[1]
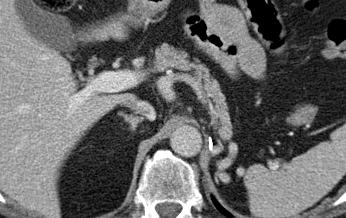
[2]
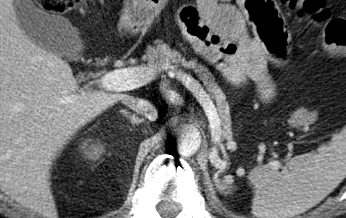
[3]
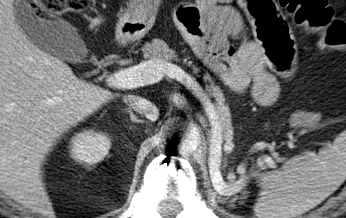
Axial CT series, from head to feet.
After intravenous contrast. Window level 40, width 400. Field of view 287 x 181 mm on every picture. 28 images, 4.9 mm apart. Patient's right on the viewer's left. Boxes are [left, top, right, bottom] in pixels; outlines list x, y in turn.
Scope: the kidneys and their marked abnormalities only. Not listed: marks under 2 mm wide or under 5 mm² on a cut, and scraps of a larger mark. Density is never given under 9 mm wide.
The right kidney comes into view on image 2. Image 3: right kidney [70, 130, 111, 164]. Images 1 to 3: no focal lesion recorded.
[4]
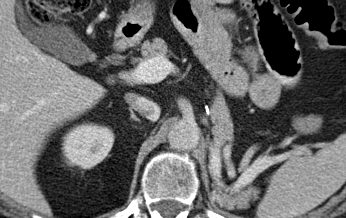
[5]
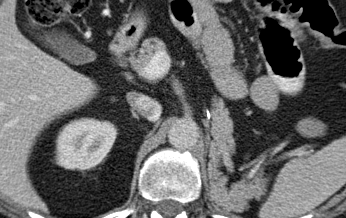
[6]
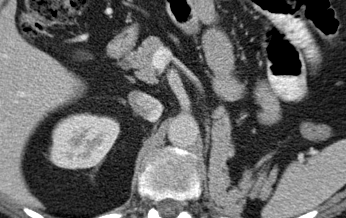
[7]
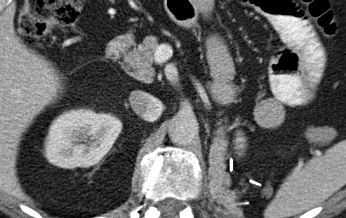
On image 4, right kidney [62, 123, 115, 171]. No focal lesion is marked on images 4 to 7.
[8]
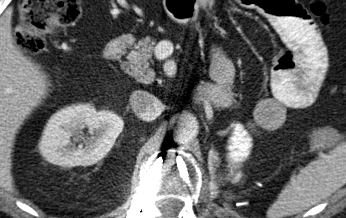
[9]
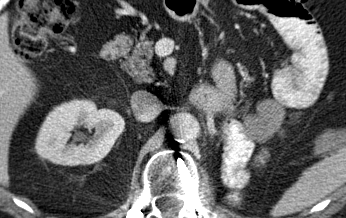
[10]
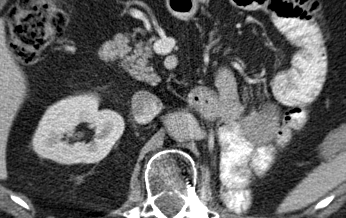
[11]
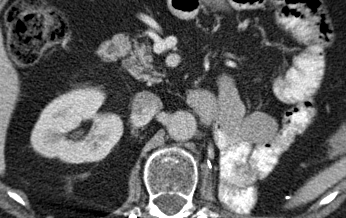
On image 11, right kidney [29, 87, 125, 165]. Images 8 to 11: no focal lesion recorded.
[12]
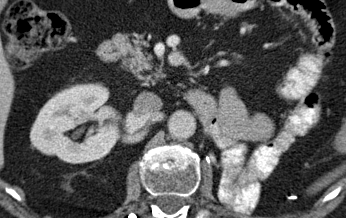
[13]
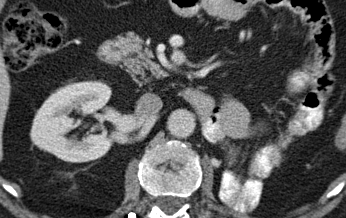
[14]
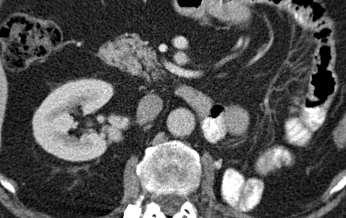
Image 13: right kidney [30, 81, 112, 164]. Images 12 to 14: no focal lesion recorded.
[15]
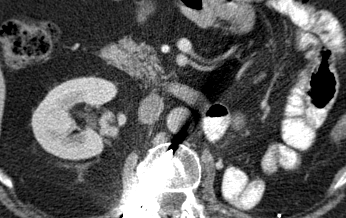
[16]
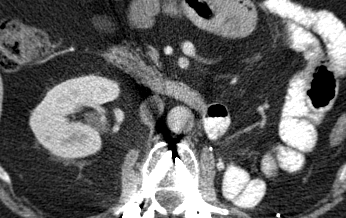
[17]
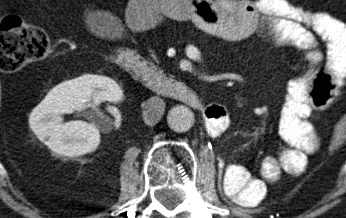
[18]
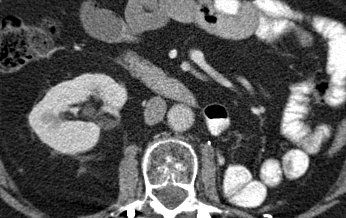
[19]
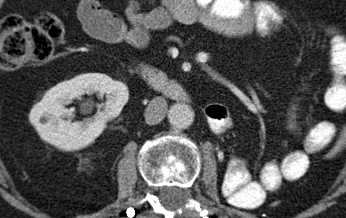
On image 16, right kidney [28, 74, 121, 159]. 5 x 4 mm focal lesion of the right kidney, posterolateral middle third, seen on image 17, [43, 135, 51, 142]. 8 x 7 mm focal lesion of the right kidney, lateral part, at the junction of the lower third and middle third, on image 19 at [38, 115, 50, 125].
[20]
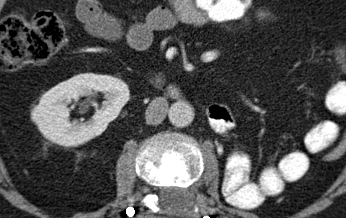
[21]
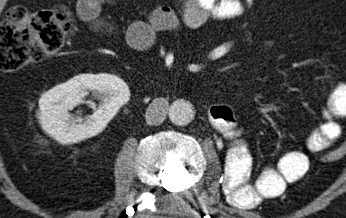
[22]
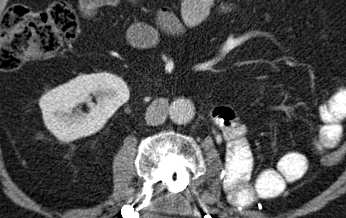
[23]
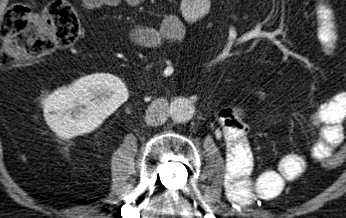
On image 23, right kidney [43, 71, 129, 140]. The right kidney has a focal lesion of 6 x 4 mm, lateral lower third, on image 23 at [48, 111, 55, 115].
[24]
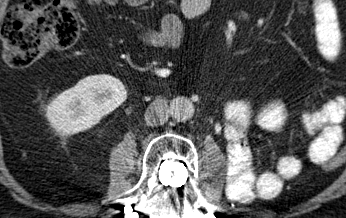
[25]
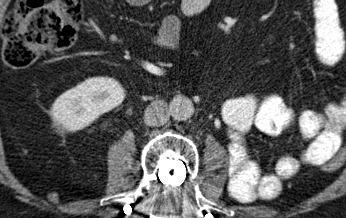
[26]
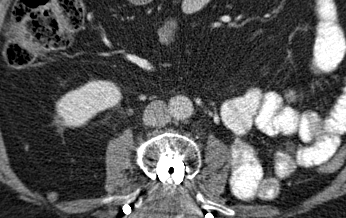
On image 24, right kidney [46, 73, 129, 136].
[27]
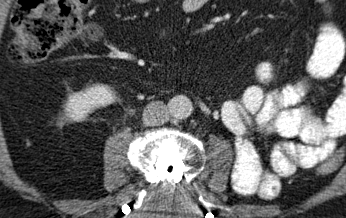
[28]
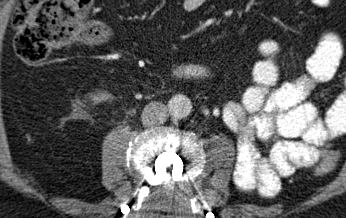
Image 28: right kidney [90, 89, 109, 105]. Images 27 to 28: no focal lesion recorded. The right kidney ends on image 28.
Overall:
The right kidney measures about 14 cm from pole to pole (tissue volume about 290 mL), with three marked focal lesions.
The left renal fossa holds no kidney.